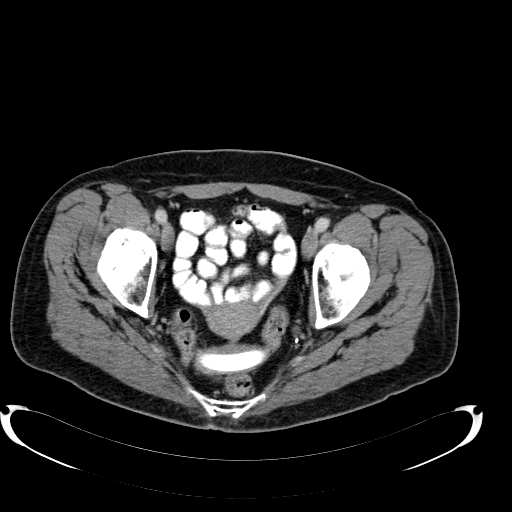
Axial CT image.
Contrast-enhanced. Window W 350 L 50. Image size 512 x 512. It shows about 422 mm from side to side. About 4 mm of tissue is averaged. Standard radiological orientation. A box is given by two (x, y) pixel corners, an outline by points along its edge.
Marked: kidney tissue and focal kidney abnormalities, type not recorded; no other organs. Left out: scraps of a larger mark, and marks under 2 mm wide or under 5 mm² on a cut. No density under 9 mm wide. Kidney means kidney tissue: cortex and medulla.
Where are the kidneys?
No kidney is on this slice, which lies roughly 15 cm below the level of the kidneys.
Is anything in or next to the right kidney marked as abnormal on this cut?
No.
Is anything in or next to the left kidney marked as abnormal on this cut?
No.